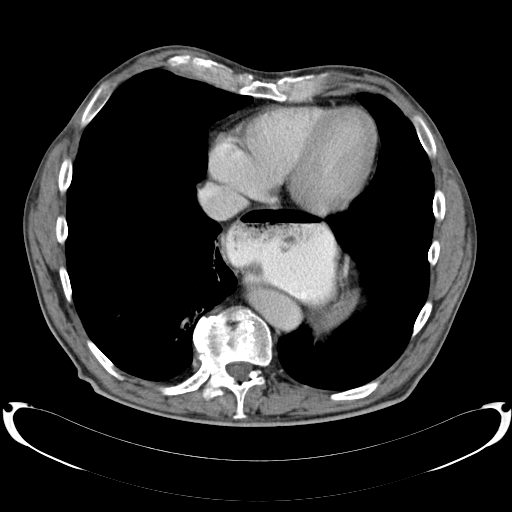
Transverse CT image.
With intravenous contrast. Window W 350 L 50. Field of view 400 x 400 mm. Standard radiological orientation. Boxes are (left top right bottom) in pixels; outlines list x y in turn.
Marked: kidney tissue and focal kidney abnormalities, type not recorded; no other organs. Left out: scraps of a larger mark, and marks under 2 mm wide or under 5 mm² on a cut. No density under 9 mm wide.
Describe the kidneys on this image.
This slice is less than 3 cm above the level of the kidneys and shows no kidney.